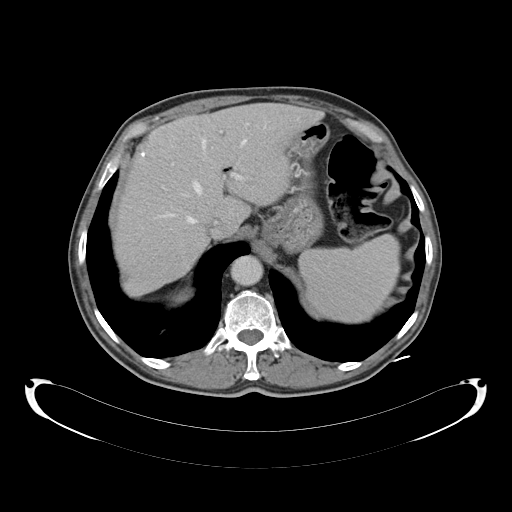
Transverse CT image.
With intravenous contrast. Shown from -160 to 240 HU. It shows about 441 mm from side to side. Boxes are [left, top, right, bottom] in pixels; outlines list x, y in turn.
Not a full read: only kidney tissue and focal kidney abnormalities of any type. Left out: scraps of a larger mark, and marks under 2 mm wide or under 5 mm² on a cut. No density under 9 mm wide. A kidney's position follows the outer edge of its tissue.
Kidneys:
This slice is less than 3 cm above the level of the kidneys and shows no kidney.